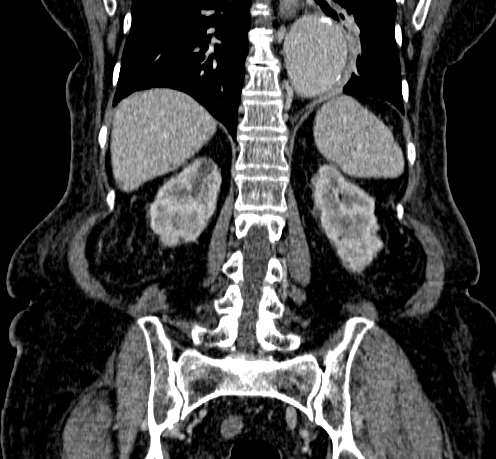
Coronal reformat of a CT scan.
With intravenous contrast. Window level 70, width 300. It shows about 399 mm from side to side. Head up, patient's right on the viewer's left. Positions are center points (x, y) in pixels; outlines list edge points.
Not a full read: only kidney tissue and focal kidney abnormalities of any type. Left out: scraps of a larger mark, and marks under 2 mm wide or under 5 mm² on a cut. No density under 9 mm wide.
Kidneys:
Right kidney tissue: outline (198, 157) (206, 157) (198, 167) (200, 172) (203, 175) (209, 175) (213, 172) (215, 168) (213, 163) (219, 168) (221, 183) (219, 187) (219, 193) (217, 195) (216, 207) (208, 224) (196, 240) (191, 244) (185, 244) (185, 240) (180, 237) (178, 240) (180, 246) (177, 248) (168, 248) (163, 244) (160, 236) (155, 233) (150, 224) (149, 213) (152, 208) (152, 203) (160, 187) (171, 176) (177, 179) (179, 177) (177, 173) (182, 171) (183, 168) (186, 168) (192, 160). Left kidney tissue: outline (322, 164) (333, 164) (346, 179) (352, 183) (356, 183) (358, 186) (365, 190) (374, 198) (374, 213) (375, 217) (377, 218) (378, 224) (377, 236) (382, 243) (382, 248) (378, 251) (378, 253) (373, 258) (373, 261) (370, 262) (363, 272) (353, 272) (343, 263) (342, 259) (339, 257) (336, 248) (333, 246) (331, 240) (328, 238) (326, 233) (323, 231) (321, 224) (322, 212) (318, 207) (314, 206) (313, 198) (313, 181) (316, 177) (317, 171).
Right renal focal lesion, at center (148, 209); seen only at its margin on this cut.
Right renal focal lesion, at center (176, 177); smaller than 5 mm in this plane.
Right renal focal lesion, at center (175, 225); seen only at its margin on this cut.
Right renal focal lesion, at center (181, 240); only its edge is cut here.
Focal lesion of the right kidney, upper pole, 6 x 5 mm, at center (186, 165).
The right kidney has a focal lesion of 14 x 13 mm, upper pole, at center (206, 166); attenuation near 25 HU, darker than the nearby kidney tissue (about 85 HU).
The left kidney has a focal lesion of 8 x 6 mm, medial part, at center (318, 211).
The left kidney has a focal lesion of 5 x 4 mm, medial part, at center (340, 237).